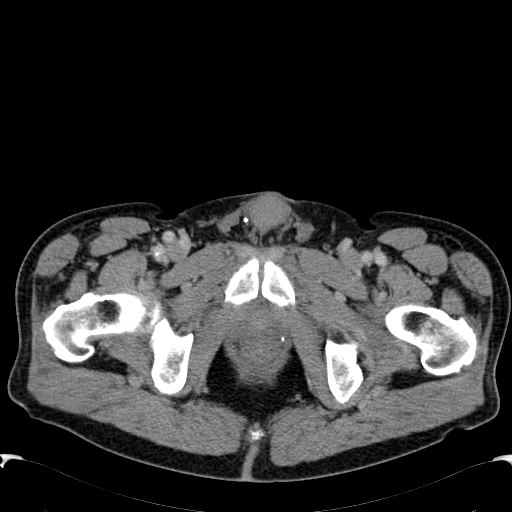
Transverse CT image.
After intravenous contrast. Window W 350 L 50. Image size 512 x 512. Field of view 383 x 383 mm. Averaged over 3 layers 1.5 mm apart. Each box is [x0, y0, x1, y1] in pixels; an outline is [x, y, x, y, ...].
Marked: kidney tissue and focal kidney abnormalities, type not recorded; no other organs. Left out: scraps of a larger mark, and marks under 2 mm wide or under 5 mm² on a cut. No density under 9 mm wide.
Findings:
The slice lies below the level of the kidneys, by about 20 cm; no kidney tissue is cut.